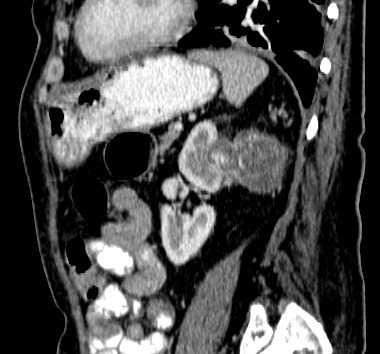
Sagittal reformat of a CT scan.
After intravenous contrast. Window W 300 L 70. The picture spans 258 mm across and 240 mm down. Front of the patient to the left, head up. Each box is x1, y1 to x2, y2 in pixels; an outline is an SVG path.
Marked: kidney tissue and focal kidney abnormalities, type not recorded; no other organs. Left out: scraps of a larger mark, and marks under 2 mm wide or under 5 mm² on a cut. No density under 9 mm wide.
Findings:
Left kidney tissue: in two parts, outline M164 204H168L173 207V210L178 219L180 215H191L193 211L196 209V207L200 204H211L215 208V224L211 234L197 255L181 266H175L169 261L166 251L162 245L161 207Z and outline M203 120H212L216 130L228 141L215 142L212 144L209 147L208 157L206 159L207 162L211 164L213 168L217 169L214 172H215L221 175H227L230 181L216 195L206 193L199 188H196L193 184H191L190 180L183 174L179 166L180 153L183 151V148L192 131Z.
| Finding and side | Description | Size on this cut | Attenuation | Position |
|---|---|---|---|---|
| focal abnormality, left kidney | posterior part | 5.5 x 4.5 cm | average density 55 HU, lower than the kidney tissue beside it (about 85 HU) | outline M250 129L258 131L260 133L272 135V138L279 140V142L287 151L288 161L285 163L286 166L283 169L284 172L282 174V183L278 184L275 187V191L268 195L252 193L245 186H241L238 182L231 181L228 179L226 175H219L214 172L216 170L212 168L206 161L208 156V147L210 144L213 142H229L231 144L233 142V138L237 133L241 131L244 132Z |